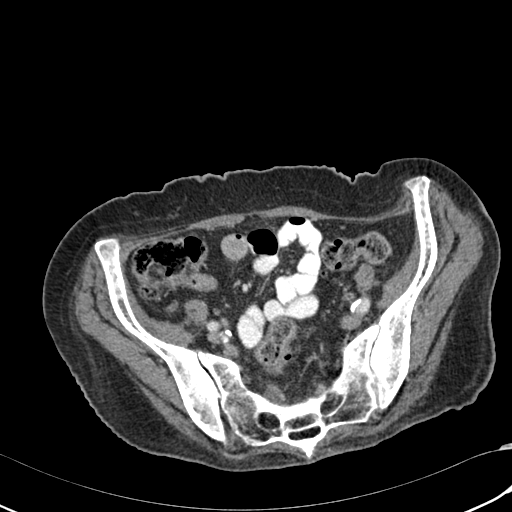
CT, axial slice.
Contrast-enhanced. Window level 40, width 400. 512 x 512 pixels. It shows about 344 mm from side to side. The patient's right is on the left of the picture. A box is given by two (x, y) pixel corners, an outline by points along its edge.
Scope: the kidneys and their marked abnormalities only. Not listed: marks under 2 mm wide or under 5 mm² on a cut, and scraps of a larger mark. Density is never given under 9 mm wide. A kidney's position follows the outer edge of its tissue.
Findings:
The slice lies below the level of the kidneys, by roughly 8 cm; no kidney tissue is cut.